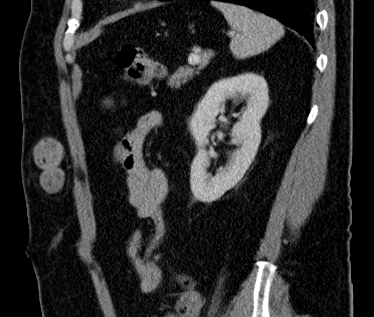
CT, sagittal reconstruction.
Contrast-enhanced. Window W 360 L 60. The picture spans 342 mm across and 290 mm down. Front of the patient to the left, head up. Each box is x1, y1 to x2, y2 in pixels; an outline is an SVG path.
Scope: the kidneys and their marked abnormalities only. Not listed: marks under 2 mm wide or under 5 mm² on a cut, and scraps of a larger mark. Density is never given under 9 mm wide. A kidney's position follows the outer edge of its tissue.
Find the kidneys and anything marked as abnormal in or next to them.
Left kidney tissue: x1=187 y1=71 x2=270 y2=206.
The left kidney shows no marked lesion here.